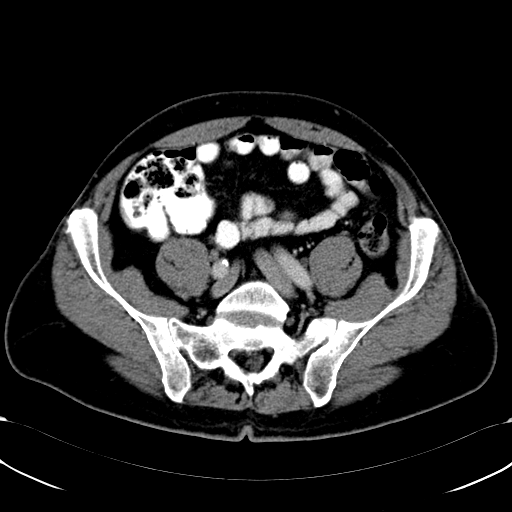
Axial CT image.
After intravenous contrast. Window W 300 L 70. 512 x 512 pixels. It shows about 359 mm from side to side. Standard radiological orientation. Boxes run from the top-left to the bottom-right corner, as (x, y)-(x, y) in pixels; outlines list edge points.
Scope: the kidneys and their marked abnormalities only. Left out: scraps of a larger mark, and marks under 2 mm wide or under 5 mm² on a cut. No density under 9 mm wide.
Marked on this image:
No kidney is on this slice, which lies about 6 cm below the level of the kidneys.